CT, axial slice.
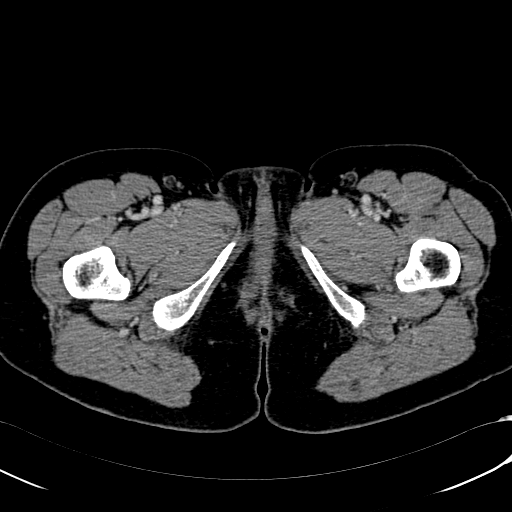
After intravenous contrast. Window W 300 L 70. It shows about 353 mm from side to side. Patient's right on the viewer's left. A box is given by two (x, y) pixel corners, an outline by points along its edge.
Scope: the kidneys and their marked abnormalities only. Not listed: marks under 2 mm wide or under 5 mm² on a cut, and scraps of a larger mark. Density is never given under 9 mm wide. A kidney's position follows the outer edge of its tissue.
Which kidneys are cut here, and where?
No kidney is on this slice, which lies roughly 22 cm below the level of the kidneys.
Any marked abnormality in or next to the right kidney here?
No.
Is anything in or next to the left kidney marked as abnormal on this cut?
No.